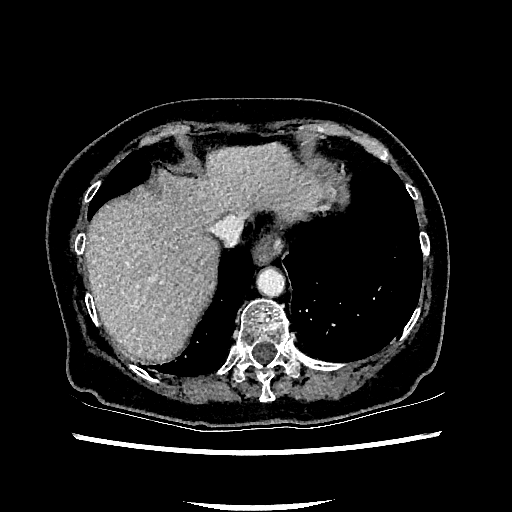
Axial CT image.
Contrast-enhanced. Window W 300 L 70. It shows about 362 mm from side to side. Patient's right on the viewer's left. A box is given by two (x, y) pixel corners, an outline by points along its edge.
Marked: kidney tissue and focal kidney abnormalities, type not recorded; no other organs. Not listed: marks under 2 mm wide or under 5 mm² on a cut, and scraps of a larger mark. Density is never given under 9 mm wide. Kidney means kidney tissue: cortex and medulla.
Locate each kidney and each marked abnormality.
This slice is roughly 5 cm above the level of the kidneys and shows no kidney.